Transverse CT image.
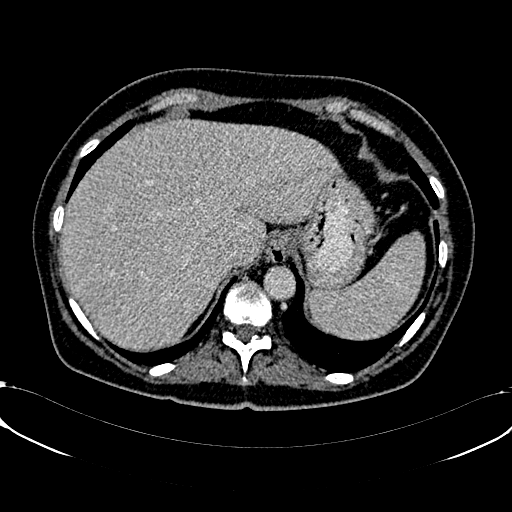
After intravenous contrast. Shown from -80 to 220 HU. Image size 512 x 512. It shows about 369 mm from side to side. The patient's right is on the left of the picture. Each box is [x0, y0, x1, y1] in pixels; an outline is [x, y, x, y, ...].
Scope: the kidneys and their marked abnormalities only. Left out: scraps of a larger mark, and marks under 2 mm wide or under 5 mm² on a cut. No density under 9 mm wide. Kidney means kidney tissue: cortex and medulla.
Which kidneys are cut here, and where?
No kidney is on this slice, which lies about 3 cm above the level of the kidneys.
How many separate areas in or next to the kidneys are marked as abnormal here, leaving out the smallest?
None.